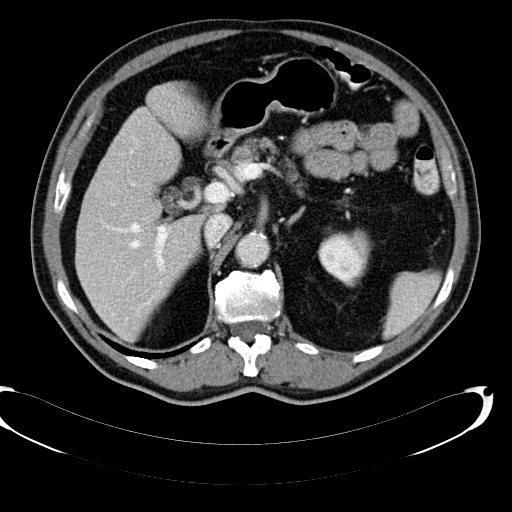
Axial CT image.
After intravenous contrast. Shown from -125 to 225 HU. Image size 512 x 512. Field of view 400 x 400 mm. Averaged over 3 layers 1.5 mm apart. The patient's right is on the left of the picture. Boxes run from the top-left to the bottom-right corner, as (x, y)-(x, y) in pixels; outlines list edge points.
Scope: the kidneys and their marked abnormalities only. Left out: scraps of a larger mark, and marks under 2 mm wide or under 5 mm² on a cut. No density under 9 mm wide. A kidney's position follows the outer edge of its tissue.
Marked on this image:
The right kidney is not seen on this cut. Left kidney tissue: (317, 228)-(369, 287), cut through its upper third.
No focal abnormality is marked in the left kidney on this image.